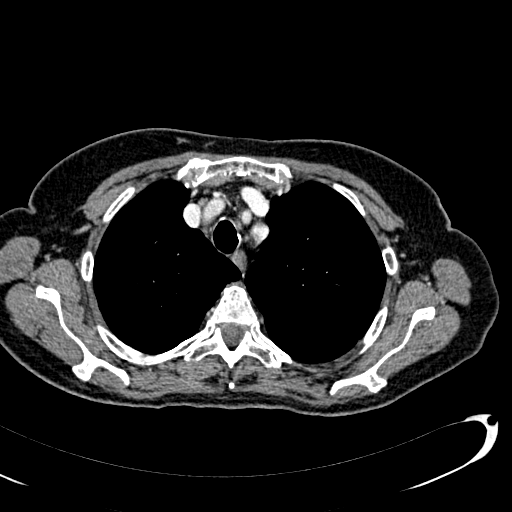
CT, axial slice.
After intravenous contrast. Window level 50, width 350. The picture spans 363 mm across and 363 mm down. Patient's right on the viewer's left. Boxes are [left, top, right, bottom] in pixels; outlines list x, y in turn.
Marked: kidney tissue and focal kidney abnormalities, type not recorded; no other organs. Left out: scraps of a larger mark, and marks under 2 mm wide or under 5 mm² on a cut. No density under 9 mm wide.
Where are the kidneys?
No kidney is on this slice, which lies about 22 cm above the level of the kidneys.
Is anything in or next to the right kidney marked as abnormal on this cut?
No.
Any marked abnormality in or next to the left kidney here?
No.